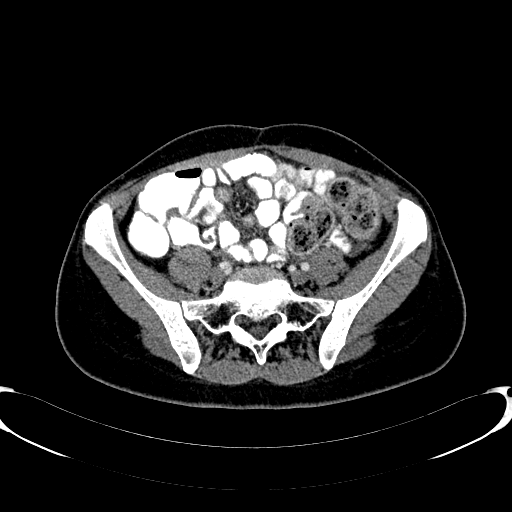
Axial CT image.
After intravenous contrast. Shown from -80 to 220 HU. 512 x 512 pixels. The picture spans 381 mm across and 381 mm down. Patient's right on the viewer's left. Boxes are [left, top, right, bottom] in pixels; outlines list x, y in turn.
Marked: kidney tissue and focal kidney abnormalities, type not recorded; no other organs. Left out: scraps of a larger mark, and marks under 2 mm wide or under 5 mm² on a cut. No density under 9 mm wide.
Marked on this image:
The slice lies below the level of the kidneys, by about 5 cm; no kidney tissue is cut.